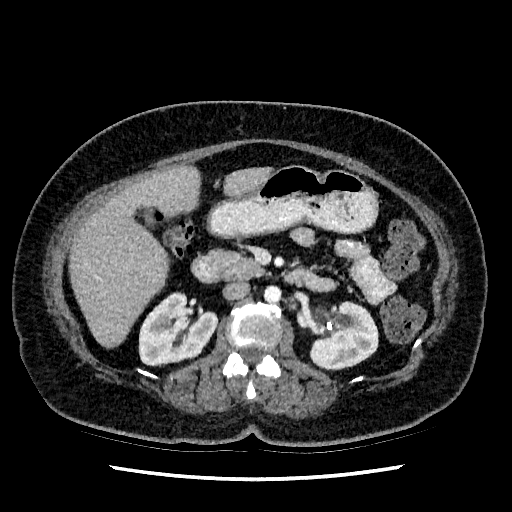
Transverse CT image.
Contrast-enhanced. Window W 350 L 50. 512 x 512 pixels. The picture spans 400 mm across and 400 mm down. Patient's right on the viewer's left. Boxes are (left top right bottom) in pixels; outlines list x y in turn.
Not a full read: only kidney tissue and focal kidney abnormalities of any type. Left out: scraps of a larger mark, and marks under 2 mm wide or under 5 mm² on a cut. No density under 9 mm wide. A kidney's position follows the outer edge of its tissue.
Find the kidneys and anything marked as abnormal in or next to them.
Right kidney (137 291 220 368); the slice crosses its interpolar region. The left renal parenchyma is at (309 300 381 372), cut through its interpolar region.
No focal lesion is recorded in either kidney on this cut.